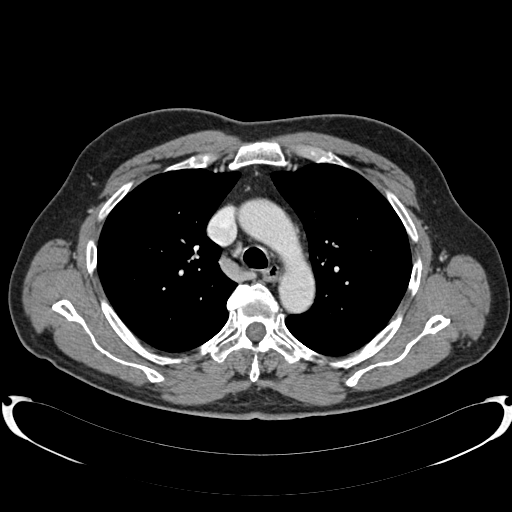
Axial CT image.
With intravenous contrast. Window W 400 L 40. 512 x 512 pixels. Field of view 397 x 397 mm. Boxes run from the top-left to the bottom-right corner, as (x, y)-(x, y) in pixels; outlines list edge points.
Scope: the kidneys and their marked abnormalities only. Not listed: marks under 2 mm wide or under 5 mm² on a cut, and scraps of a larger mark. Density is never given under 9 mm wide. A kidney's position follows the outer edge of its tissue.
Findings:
No kidney is on this slice, which lies roughly 20 cm above the level of the kidneys.